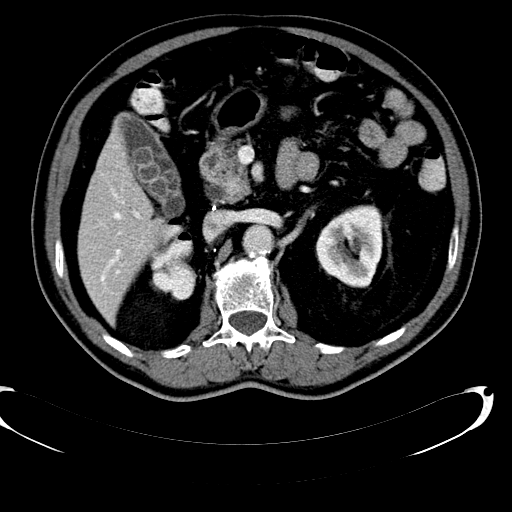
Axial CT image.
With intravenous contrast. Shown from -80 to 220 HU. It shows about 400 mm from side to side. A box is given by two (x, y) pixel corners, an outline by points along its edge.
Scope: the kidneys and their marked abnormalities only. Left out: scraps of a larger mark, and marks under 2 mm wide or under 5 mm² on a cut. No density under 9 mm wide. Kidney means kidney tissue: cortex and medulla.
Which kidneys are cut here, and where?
The right kidney is absent. Left kidney tissue: outline (358, 206) (374, 206) (379, 211) (381, 218) (381, 237) (383, 238) (383, 246) (381, 247) (381, 256) (378, 265) (376, 266) (375, 274) (372, 277) (371, 283) (367, 287) (353, 287) (352, 285) (343, 283) (341, 280) (326, 273) (320, 264) (316, 251) (317, 239) (319, 238) (321, 232) (323, 231) (326, 225) (333, 219) (337, 218) (344, 211), at the level of its upper pole.
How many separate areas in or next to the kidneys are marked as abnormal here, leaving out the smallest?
None to list on this cut.